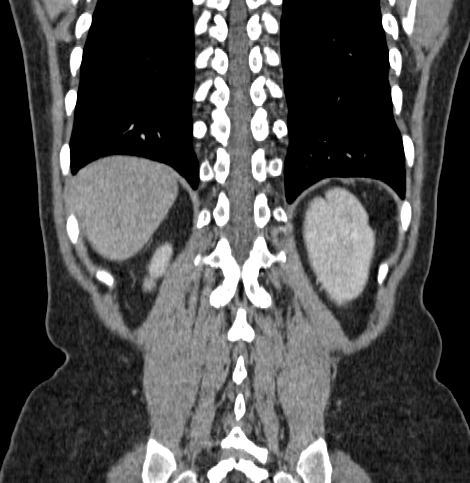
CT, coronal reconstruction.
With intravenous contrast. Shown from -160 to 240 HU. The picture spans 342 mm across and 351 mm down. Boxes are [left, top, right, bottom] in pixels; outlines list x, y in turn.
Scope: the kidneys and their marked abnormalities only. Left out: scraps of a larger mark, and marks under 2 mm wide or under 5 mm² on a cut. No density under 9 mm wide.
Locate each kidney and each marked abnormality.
Right kidney tissue: outline [160, 244, 172, 244, 173, 246, 173, 262, 168, 270, 164, 274, 157, 278, 154, 291, 145, 291, 143, 285, 146, 281, 146, 277, 148, 273, 147, 264, 148, 261, 158, 249]. Left kidney tissue: outline [331, 188, 344, 188, 351, 192, 359, 200, 375, 233, 375, 251, 369, 263, 369, 274, 364, 282, 364, 290, 360, 295, 357, 297, 353, 297, 350, 301, 331, 301, 331, 299, 327, 297, 317, 279, 315, 270, 308, 262, 308, 249, 303, 239, 303, 234, 305, 232, 304, 228, 306, 226, 306, 217, 313, 207, 314, 199, 319, 196, 324, 196, 326, 192].
No focal abnormality is marked in either kidney on this image.